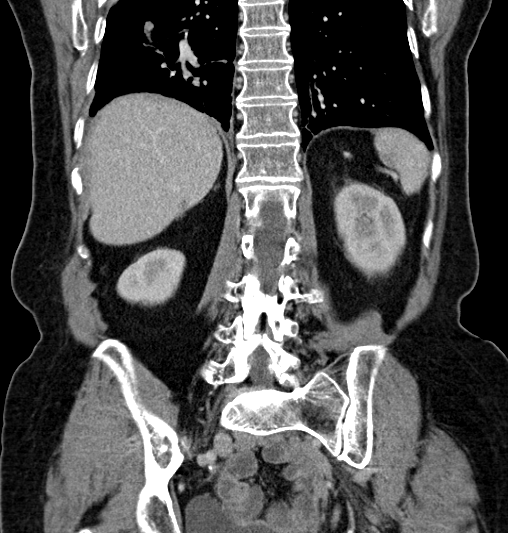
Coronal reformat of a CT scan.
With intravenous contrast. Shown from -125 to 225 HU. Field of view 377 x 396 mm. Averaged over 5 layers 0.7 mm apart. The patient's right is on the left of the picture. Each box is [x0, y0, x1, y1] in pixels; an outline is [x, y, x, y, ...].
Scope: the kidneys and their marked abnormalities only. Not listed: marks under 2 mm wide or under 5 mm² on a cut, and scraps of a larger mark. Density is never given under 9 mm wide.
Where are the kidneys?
Right kidney [115, 246, 186, 307]. The left renal parenchyma is at [334, 182, 408, 276].
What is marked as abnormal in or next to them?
No focal abnormality is marked in either kidney on this image.